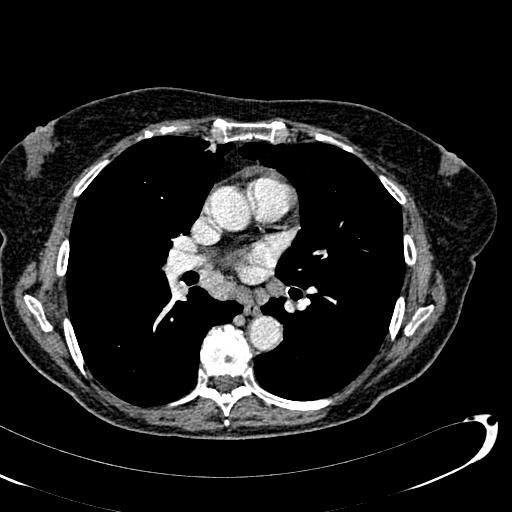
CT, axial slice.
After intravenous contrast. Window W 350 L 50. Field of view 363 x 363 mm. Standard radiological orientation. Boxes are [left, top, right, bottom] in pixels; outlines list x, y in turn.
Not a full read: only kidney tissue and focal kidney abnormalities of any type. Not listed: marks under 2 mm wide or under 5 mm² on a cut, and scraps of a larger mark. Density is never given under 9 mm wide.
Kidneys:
This slice is roughly 13 cm above the level of the kidneys and shows no kidney.